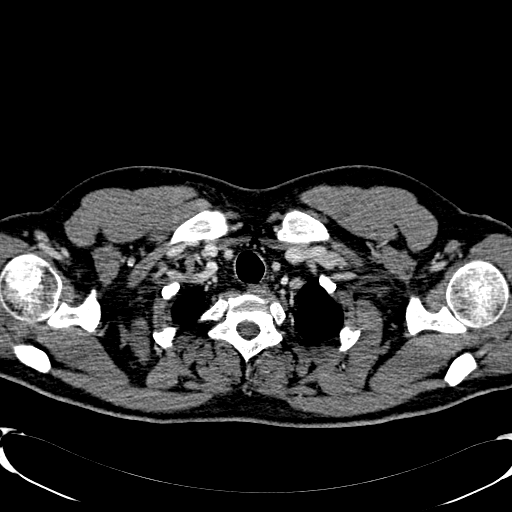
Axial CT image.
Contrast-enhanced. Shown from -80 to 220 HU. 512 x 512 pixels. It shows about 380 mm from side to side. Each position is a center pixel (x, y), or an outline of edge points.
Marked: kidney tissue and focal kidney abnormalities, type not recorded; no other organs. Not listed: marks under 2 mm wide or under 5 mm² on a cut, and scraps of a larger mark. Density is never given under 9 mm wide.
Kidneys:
No kidney is on this slice, which lies about 24 cm above the level of the kidneys.